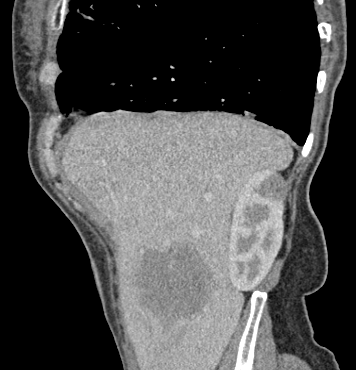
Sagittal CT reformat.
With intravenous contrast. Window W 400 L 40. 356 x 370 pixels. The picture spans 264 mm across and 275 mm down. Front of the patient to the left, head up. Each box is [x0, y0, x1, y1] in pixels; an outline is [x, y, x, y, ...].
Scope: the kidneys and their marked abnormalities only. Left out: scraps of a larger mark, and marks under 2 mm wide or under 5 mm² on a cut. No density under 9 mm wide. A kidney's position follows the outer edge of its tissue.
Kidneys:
Right kidney tissue: outline [274, 169, 277, 175, 270, 176, 265, 181, 266, 191, 259, 194, 264, 198, 272, 198, 274, 201, 285, 200, 282, 245, 279, 253, 275, 258, 274, 264, 264, 280, 255, 289, 244, 291, 239, 289, 232, 281, 231, 269, 229, 266, 229, 242, 234, 220, 235, 206, 237, 198, 244, 183, 253, 174, 263, 170].
[{"finding": "focal abnormality", "kidney": "right", "site": "posterior part", "size": "23 mm", "density": "mean about 60 HU, darker than the nearby kidney tissue (about 130 HU)", "location": "outline [271, 175, 281, 175, 285, 181, 286, 188, 289, 190, 290, 196, 287, 197, 283, 201, 280, 200, 279, 201, 273, 201, 271, 198, 263, 198, 259, 193, 264, 192, 266, 191, 265, 190, 265, 180]"}]